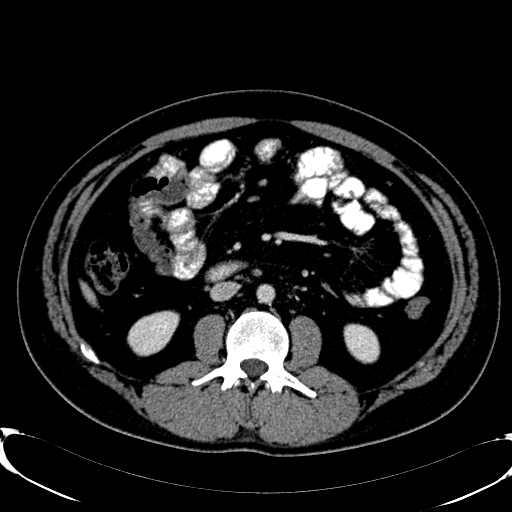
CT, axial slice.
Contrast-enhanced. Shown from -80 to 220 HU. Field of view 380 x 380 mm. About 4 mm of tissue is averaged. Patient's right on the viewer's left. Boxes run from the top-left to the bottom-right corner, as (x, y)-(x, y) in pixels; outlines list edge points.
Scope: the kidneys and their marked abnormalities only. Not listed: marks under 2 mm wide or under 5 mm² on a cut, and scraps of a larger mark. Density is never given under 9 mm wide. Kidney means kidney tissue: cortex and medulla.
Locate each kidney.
Right kidney tissue: outline (160, 311) (172, 311) (173, 313) (179, 315) (177, 329) (172, 335) (171, 340) (162, 350) (154, 354) (151, 354) (150, 356) (140, 356) (129, 345) (129, 331) (139, 319) (146, 317) (147, 315) (159, 313), cut through its lower third. Left kidney tissue: outline (354, 324) (362, 325) (370, 329) (376, 335) (380, 346) (380, 353) (375, 361) (363, 362) (356, 358) (348, 349) (345, 341) (345, 329) (347, 326), cut through its lower third.
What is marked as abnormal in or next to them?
No abnormality is recorded in either kidney on this cut.